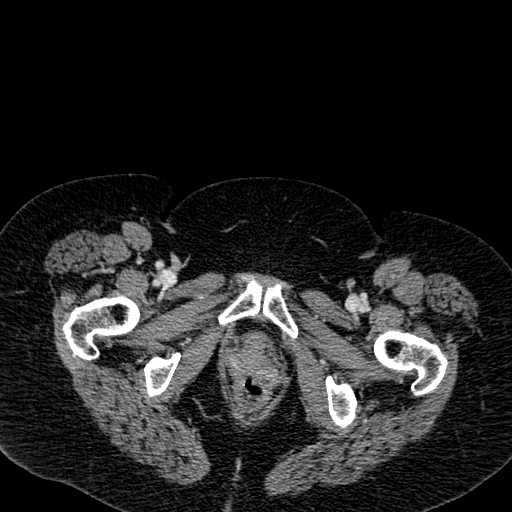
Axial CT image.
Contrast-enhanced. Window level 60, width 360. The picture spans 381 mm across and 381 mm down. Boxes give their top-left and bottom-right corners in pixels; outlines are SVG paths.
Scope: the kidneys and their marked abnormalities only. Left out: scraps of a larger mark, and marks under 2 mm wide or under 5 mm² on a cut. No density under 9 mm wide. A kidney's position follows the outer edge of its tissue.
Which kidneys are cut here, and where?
This slice is roughly 18 cm below the level of the kidneys and shows no kidney.
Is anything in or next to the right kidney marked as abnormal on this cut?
No.
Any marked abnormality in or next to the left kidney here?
No.